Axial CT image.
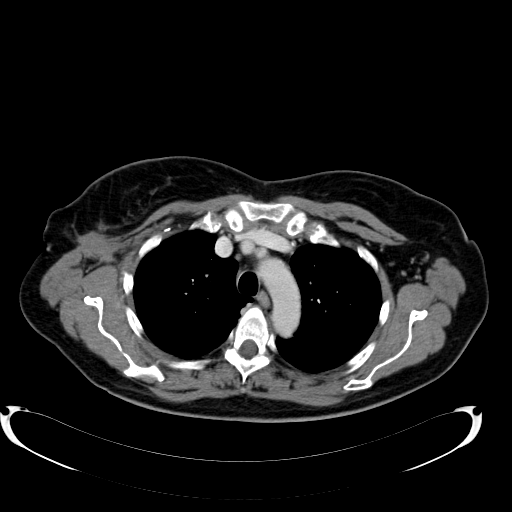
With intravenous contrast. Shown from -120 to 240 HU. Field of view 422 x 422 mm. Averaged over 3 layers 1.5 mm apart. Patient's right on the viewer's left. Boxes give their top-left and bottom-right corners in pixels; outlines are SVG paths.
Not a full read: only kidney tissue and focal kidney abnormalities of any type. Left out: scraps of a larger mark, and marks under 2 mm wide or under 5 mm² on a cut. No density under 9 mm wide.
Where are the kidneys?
The slice lies above the level of the kidneys, by roughly 18 cm; no kidney tissue is cut.
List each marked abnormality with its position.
None.